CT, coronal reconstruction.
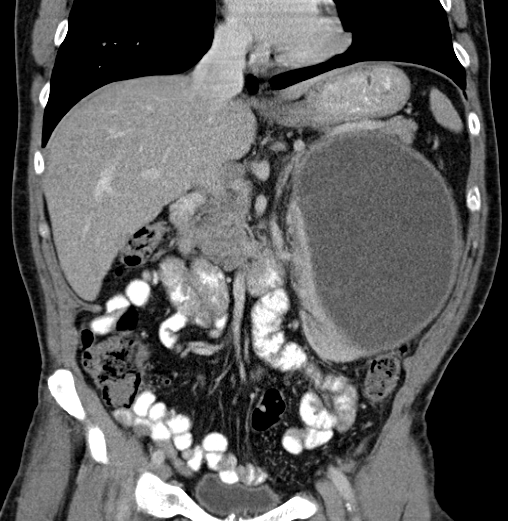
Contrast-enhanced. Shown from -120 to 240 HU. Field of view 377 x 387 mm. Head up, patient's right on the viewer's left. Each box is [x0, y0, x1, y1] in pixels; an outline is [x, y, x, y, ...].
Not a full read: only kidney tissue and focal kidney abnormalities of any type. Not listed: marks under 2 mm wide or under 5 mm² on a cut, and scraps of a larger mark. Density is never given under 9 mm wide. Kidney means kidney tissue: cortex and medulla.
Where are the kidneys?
The right kidney is not seen on this cut. Left kidney tissue: outline [293, 194, 302, 213, 302, 228, 306, 238, 307, 255, 313, 271, 312, 283, 318, 303, 322, 308, 324, 314, 329, 317, 328, 319, 331, 322, 331, 325, 333, 326, 332, 329, 334, 332, 344, 340, 344, 342, 349, 346, 349, 349, 359, 352, 357, 355, 361, 357, 357, 361, 333, 362, 324, 359, 314, 350, 306, 336, 295, 288, 295, 264, 288, 247, 287, 218, 289, 199].
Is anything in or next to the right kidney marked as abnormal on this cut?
No.
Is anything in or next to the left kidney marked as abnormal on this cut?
Yes. 167 mm focal abnormality of the left kidney, outline [358, 131, 382, 132, 387, 136, 408, 145, 425, 157, 435, 167, 451, 196, 457, 215, 459, 232, 459, 243, 457, 249, 457, 273, 451, 287, 450, 294, 437, 316, 432, 321, 429, 322, 418, 334, 412, 336, 397, 347, 370, 356, 357, 356, 356, 354, 359, 352, 358, 352, 349, 350, 347, 348, 348, 346, 344, 344, 344, 342, 332, 330, 333, 328, 328, 321, 329, 318, 324, 315, 322, 309, 317, 302, 315, 291, 312, 284, 313, 272, 307, 256, 306, 239, 302, 230, 302, 214, 293, 196, 294, 178, 297, 166, 308, 151, 317, 142, 332, 135]; mean about 15 HU, hypodense to the adjacent parenchyma (95 HU).